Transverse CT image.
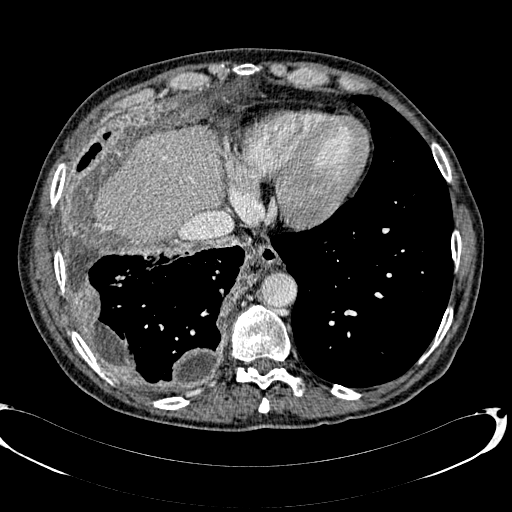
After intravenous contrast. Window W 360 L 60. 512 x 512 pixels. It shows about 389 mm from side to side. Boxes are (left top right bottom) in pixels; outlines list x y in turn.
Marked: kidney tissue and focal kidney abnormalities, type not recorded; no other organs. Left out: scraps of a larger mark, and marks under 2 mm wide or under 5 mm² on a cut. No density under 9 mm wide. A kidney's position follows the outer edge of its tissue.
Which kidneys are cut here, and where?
This slice is roughly 6 cm above the level of the kidney and shows no kidney.
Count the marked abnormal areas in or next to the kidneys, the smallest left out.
None.